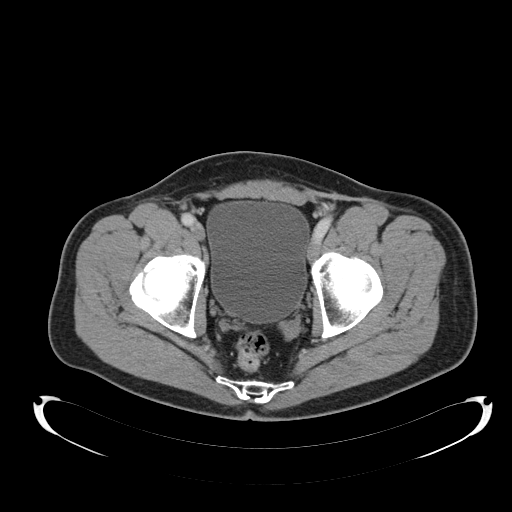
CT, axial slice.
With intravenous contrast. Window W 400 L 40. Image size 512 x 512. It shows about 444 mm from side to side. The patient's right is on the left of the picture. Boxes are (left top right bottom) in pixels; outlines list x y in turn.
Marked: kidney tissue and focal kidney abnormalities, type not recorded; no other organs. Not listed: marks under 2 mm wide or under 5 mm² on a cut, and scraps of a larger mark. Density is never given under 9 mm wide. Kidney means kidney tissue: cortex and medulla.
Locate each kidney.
No kidney is on this slice, which lies roughly 15 cm below the level of the kidneys.
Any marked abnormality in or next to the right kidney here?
No.
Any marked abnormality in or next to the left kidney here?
No.